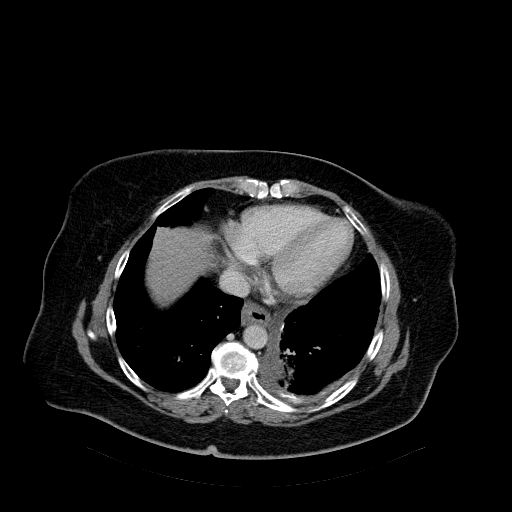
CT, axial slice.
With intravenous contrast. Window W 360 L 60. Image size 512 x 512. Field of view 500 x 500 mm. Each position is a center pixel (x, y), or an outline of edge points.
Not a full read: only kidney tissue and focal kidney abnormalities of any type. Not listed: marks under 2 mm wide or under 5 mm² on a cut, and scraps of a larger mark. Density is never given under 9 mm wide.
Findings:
No kidney is on this slice, which lies about 8 cm above the level of the kidneys.